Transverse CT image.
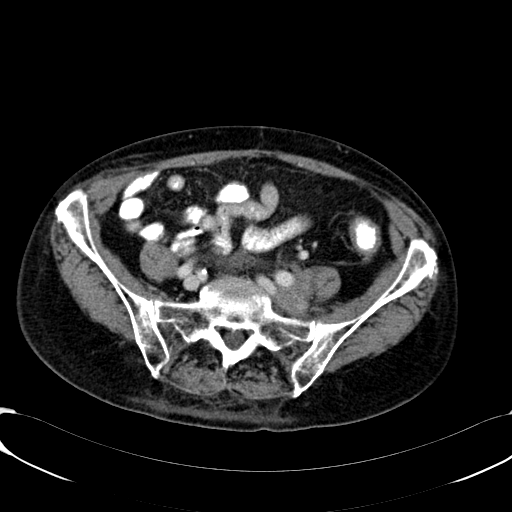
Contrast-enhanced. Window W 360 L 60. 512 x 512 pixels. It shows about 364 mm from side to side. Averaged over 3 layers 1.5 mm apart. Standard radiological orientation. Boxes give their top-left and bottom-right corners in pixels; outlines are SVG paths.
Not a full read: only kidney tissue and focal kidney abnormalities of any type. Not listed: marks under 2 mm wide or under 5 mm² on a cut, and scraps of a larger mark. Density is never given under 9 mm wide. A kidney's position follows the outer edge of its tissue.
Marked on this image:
This slice is about 5 cm below the level of the kidneys and shows no kidney.